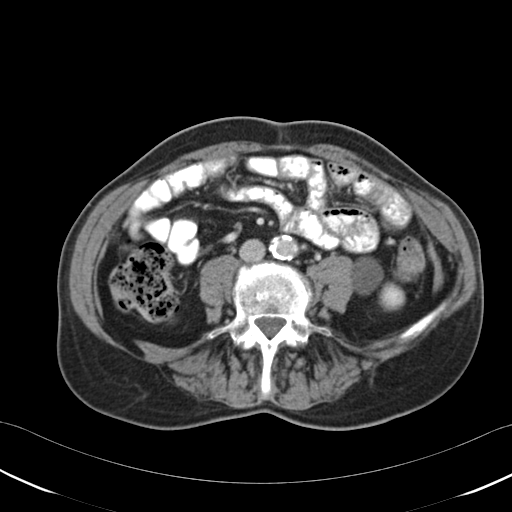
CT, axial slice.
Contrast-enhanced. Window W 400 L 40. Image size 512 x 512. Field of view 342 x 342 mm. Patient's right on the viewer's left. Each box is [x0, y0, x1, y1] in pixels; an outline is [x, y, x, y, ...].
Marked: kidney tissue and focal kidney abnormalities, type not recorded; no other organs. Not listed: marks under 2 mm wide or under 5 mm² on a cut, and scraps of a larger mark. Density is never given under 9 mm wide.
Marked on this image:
This cut lies at the very end of the right kidney. The left renal parenchyma is at [378, 282, 407, 311], at the level of its lower pole.
- 27 x 23 mm lesion of the left kidney, anteromedial part, outline [361, 256, 369, 256, 377, 260, 382, 266, 384, 271, 384, 277, 382, 281, 375, 291, 368, 296, 363, 296, 356, 293, 351, 288, 352, 264, 358, 257]; average density 10 HU, near water density.